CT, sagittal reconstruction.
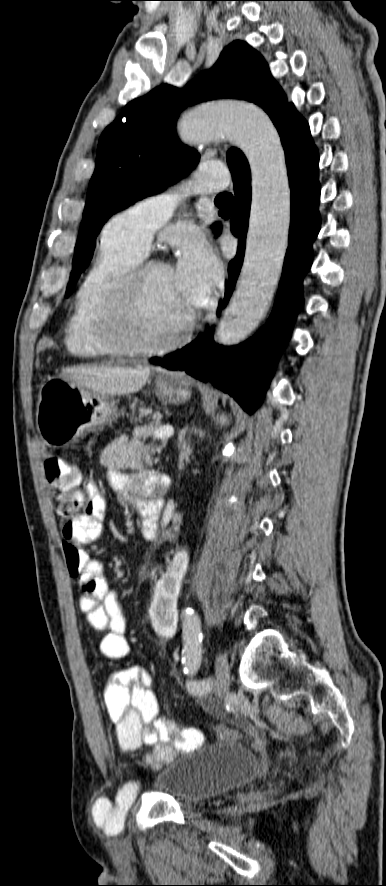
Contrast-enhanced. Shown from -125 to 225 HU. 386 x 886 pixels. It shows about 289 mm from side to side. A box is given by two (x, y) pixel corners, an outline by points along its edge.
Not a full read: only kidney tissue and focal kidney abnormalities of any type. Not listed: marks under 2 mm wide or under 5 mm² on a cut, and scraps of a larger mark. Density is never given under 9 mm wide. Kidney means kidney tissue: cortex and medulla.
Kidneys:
Left kidney tissue: outline (179, 549) (183, 549) (187, 552) (188, 559) (178, 605) (177, 632) (173, 635) (172, 638) (163, 638) (154, 631) (153, 625) (149, 619) (149, 609) (151, 607) (158, 580) (162, 578) (174, 553).
The left kidney shows no marked lesion here.